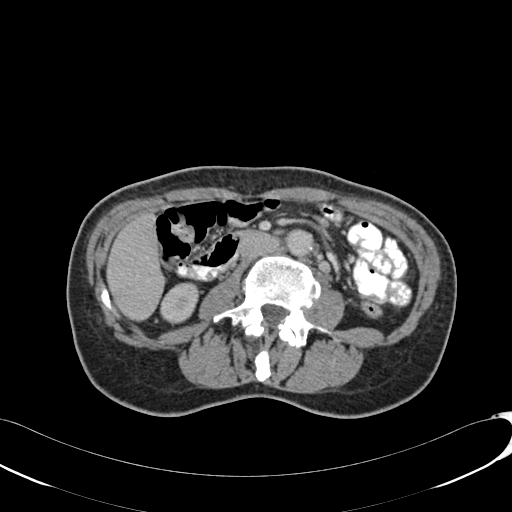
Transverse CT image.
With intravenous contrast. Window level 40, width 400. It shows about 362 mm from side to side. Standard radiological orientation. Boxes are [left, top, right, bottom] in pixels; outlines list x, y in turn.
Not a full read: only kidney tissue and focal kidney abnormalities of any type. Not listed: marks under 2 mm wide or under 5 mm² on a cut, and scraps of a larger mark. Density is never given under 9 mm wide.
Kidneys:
The right renal parenchyma is at [159, 281, 201, 326], at the level of its lower pole. The left kidney is not seen on this cut.
No lesion is recorded in the right kidney on this cut.